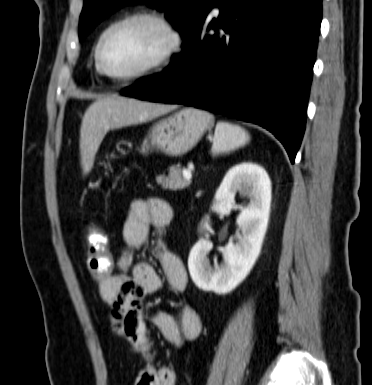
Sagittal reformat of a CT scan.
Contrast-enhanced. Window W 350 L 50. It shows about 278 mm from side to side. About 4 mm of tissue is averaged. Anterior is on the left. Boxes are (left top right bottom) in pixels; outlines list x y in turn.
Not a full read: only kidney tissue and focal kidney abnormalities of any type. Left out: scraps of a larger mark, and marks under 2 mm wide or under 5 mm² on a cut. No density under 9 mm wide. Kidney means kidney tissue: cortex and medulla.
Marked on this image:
Left kidney tissue: (186 160 274 297).
[{"finding": "focal lesion", "kidney": "left", "notes": "seen only at its margin on this cut", "location": "(209 267 216 273)"}]